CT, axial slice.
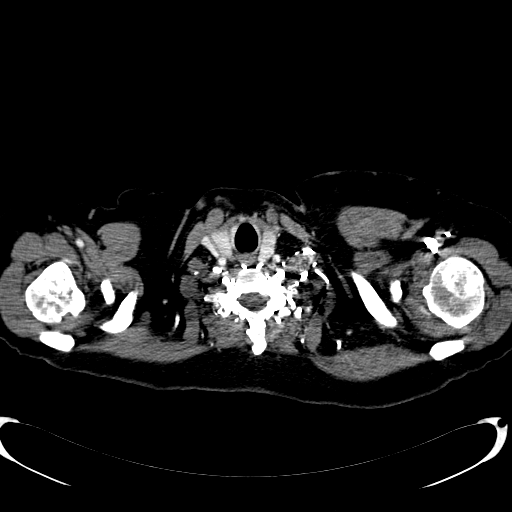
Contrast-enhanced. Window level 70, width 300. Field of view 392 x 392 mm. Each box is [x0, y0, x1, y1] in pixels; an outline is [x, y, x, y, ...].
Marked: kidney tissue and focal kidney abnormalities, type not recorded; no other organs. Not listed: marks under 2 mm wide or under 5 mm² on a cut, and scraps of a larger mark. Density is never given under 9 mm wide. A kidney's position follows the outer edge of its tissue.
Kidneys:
The slice lies above the level of the kidneys, by roughly 30 cm; no kidney tissue is cut.